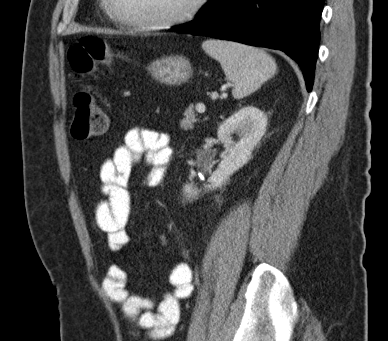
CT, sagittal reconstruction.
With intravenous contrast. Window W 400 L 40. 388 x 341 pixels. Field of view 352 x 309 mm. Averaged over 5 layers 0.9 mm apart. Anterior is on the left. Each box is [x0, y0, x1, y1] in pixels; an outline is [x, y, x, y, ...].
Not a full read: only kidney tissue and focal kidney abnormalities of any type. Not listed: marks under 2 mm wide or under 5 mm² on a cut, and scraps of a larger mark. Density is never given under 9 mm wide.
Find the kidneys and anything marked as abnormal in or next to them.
Left kidney tissue: in two parts, outline [189, 182, 194, 186, 195, 190, 198, 193, 197, 196, 195, 197, 184, 196, 182, 190, 184, 188, 185, 184] and outline [246, 106, 254, 106, 259, 108, 264, 113, 266, 117, 265, 133, 257, 144, 250, 159, 245, 165, 231, 174, 220, 187, 208, 189, 205, 184, 210, 179, 211, 175, 216, 170, 222, 159, 228, 153, 223, 143, 218, 138, 218, 128, 232, 114].
No abnormality is recorded in the left kidney on this cut.